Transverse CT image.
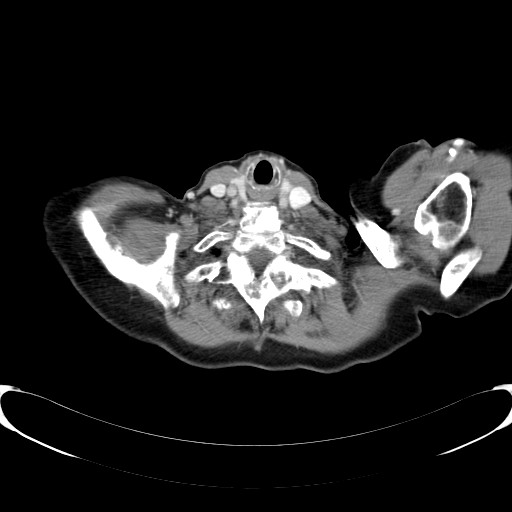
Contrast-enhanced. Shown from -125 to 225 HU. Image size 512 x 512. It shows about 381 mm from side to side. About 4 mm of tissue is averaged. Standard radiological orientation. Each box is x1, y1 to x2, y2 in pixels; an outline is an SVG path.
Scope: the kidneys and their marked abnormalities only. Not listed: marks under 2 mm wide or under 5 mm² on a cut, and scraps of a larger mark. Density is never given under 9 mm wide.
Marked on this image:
No kidney is on this slice, which lies roughly 21 cm above the level of the kidneys.